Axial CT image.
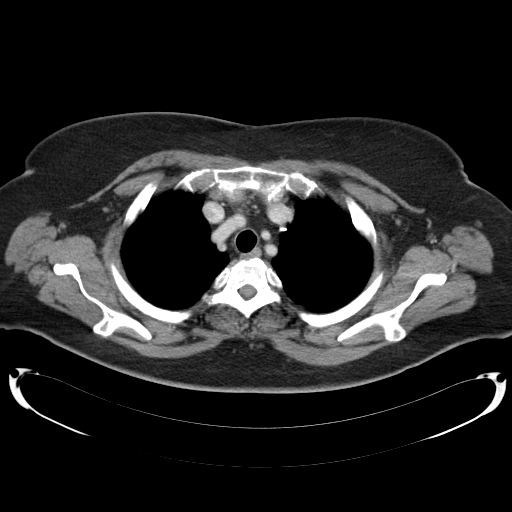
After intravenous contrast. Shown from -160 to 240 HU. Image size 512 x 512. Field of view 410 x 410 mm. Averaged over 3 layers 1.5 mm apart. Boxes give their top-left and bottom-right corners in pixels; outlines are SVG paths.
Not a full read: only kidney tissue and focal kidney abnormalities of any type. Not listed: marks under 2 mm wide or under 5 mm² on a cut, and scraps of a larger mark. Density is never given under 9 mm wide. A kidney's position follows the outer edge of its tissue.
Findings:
No kidney is on this slice, which lies roughly 29 cm above the level of the kidney.